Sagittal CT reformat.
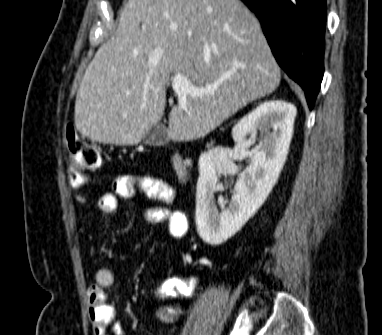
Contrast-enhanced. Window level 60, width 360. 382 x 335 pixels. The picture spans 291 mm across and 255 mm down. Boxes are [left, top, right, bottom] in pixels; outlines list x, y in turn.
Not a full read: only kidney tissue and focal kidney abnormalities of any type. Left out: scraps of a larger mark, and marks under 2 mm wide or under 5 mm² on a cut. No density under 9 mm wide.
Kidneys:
Right kidney tissue: [194, 98, 298, 246].
No focal abnormality is marked in the right kidney on this image.